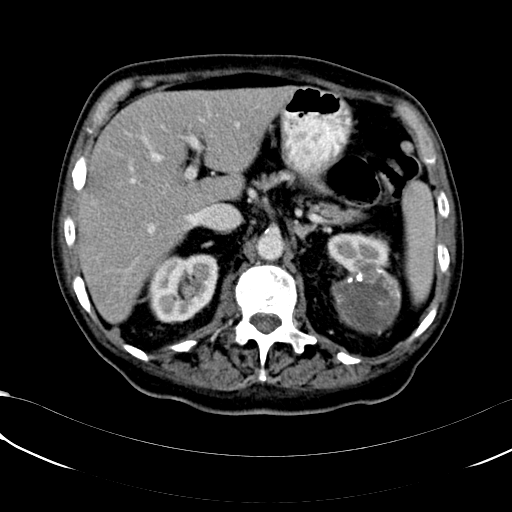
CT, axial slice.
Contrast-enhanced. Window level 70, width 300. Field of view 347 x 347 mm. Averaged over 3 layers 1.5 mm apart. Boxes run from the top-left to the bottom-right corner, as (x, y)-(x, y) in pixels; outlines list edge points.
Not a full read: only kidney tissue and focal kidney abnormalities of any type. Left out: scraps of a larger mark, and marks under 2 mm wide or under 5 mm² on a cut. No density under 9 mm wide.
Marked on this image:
Right kidney tissue: (149, 253)-(220, 324), cut through its upper pole. Left kidney tissue: outline (366, 235) (379, 238) (387, 244) (388, 256) (386, 264) (383, 267) (383, 269) (364, 269) (351, 275) (336, 267) (330, 255) (330, 239) (336, 236).
- The left kidney has a focal lesion of 47 by 45 mm, outline (363, 269) (385, 270) (389, 273) (400, 287) (401, 307) (392, 323) (382, 332) (357, 331) (352, 329) (341, 321) (337, 311) (334, 295) (334, 285) (342, 279) (348, 278) (351, 275); attenuation near 50 HU, hypodense to the adjacent parenchyma (105 HU), with spots above 300 HU.
No focal abnormality is marked in the right kidney on this image.